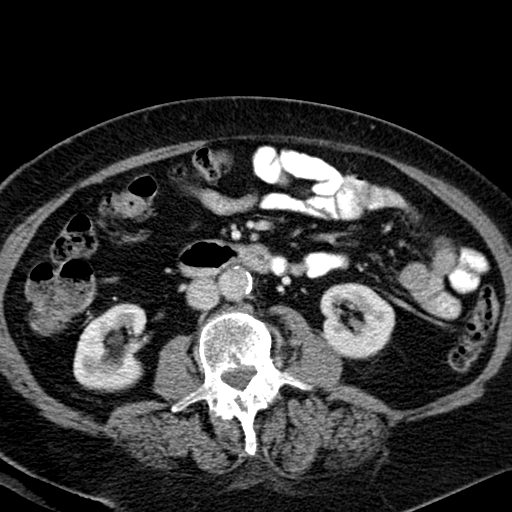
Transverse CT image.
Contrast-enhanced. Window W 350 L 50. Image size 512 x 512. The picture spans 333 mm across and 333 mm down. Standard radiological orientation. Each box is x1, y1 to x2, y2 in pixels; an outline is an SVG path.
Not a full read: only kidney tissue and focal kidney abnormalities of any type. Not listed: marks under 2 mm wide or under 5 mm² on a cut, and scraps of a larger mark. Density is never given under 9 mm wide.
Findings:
Right kidney x1=71 y1=302 x2=148 y2=391. The left renal parenchyma is at x1=319 y1=281 x2=397 y2=360.
No focal abnormality is recorded in either kidney on this cut.